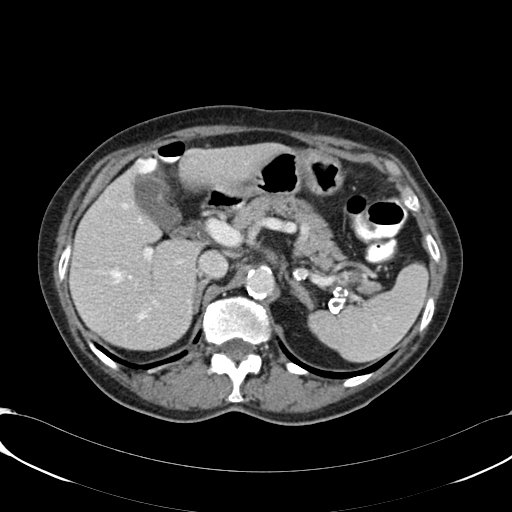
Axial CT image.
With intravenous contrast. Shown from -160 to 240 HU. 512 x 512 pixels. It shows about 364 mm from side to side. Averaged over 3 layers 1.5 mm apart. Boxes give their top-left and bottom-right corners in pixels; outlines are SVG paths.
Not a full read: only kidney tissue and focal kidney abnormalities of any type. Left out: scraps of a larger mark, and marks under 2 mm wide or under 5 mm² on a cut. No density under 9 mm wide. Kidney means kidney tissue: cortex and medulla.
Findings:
The slice lies above the level of the kidneys, by less than 3 cm; no kidney tissue is cut.